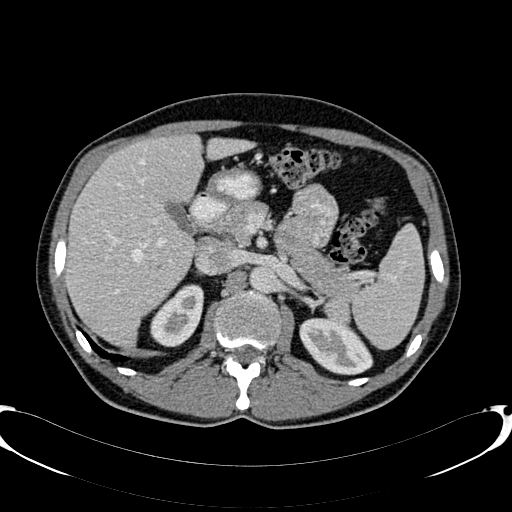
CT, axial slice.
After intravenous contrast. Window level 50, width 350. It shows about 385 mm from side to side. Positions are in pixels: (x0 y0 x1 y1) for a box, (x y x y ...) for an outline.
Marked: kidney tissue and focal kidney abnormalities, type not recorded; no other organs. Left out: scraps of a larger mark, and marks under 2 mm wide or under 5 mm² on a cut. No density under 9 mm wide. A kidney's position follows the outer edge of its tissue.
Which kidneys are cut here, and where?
Right kidney tissue: outline (189 285 197 285 203 289 203 311 199 324 197 326 197 329 186 341 178 346 165 347 153 338 151 334 151 321 156 312 164 305 170 302 185 286); the slice crosses its upper pole. Left kidney tissue: outline (308 319 333 319 341 321 346 324 358 336 367 351 371 355 373 360 372 366 363 373 357 375 338 374 323 367 324 366 318 360 315 359 310 352 309 353 308 349 302 342 299 335 301 323), cut through its upper pole.
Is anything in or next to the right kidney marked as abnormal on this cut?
No. The right kidney shows no marked focal lesion here.
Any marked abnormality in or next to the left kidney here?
No. The left kidney shows no marked focal lesion here.